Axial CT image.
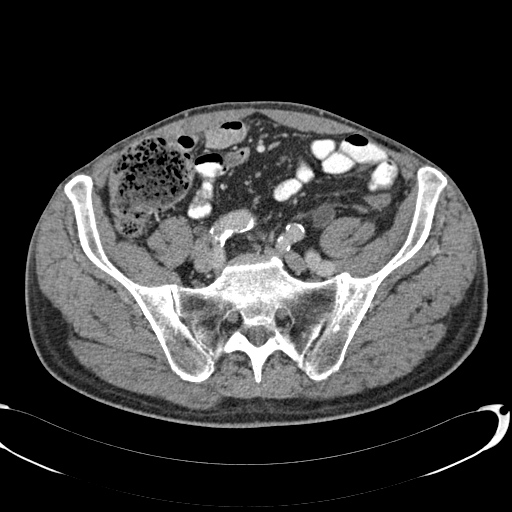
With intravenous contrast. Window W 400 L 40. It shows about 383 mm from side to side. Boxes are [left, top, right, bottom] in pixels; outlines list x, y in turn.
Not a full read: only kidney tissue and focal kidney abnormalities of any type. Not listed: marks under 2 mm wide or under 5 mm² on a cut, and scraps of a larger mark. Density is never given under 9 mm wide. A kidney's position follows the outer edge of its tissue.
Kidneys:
No kidney is on this slice, which lies less than 3 cm below the level of the kidneys.